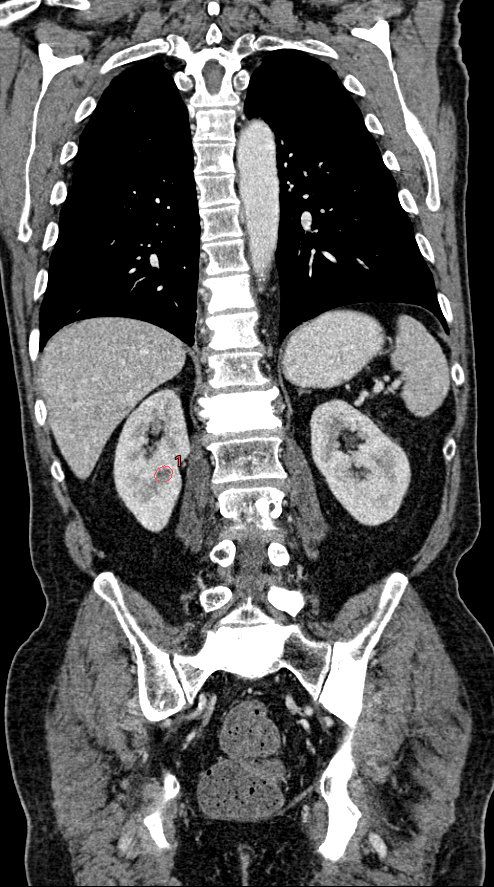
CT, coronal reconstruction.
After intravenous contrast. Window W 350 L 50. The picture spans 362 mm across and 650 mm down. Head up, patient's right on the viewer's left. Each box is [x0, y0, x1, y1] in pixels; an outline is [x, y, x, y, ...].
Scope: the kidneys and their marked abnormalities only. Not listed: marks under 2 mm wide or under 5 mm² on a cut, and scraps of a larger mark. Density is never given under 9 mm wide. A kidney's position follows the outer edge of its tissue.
Right kidney tissue: [112, 388, 192, 533]. Left kidney tissue: [308, 398, 413, 528].
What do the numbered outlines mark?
1. Focal lesion of the right kidney, medial interpolar region, 12 mm.